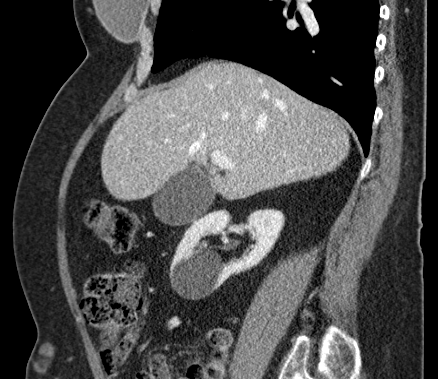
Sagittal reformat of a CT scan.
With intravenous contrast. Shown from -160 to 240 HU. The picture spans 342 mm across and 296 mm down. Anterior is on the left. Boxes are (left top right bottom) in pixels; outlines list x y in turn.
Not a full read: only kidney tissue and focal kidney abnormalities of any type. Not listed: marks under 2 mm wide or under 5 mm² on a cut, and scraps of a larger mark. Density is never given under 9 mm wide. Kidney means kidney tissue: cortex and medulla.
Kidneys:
Right kidney tissue: in two parts, outline (217 211 226 211 226 213 230 217 230 222 222 230 216 233 211 233 203 236 197 244 197 246 200 251 191 254 179 262 170 272 173 257 183 237 188 232 188 229 196 221 204 216) and outline (265 209 278 211 283 216 282 228 273 246 263 259 256 265 246 270 234 272 217 289 214 289 222 271 222 262 230 264 238 263 251 251 255 245 256 232 250 222 250 217 254 212).
[{"finding": "abnormality", "kidney": "right", "site": "anterior part", "size": "44 x 35 mm", "density": "average density 5 HU, close to water in density, darker than the nearby kidney tissue (about 145 HU)", "location": "outline (201 250 212 251 220 256 222 262 222 272 217 284 209 295 201 298 185 297 177 293 172 285 172 271 178 262 188 255)"}]